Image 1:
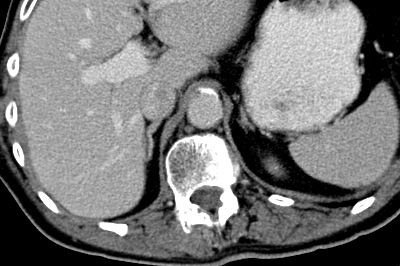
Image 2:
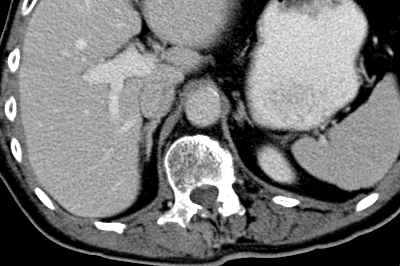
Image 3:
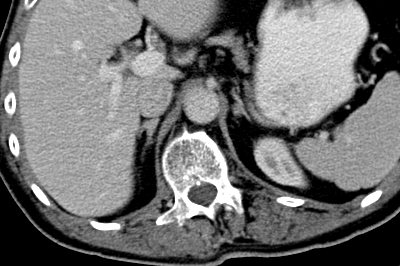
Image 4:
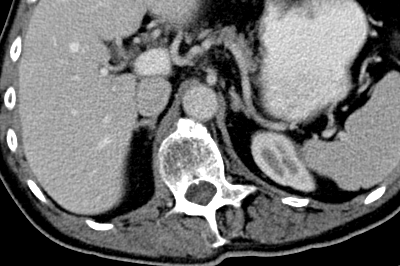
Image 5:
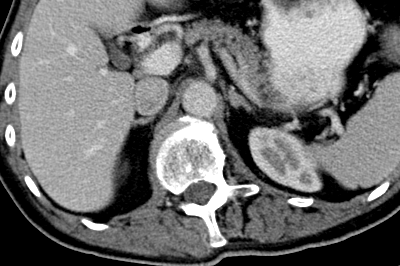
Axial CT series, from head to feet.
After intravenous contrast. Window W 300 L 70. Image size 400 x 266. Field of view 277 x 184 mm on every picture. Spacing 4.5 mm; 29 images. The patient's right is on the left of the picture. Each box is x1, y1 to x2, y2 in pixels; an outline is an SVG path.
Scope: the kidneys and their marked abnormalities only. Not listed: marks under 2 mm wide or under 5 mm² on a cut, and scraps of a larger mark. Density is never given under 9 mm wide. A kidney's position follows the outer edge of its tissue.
The left kidney comes into view on image 1. Image 5: left kidney x1=248 y1=126 x2=323 y2=194. Images 1 to 5: no focal lesion recorded.
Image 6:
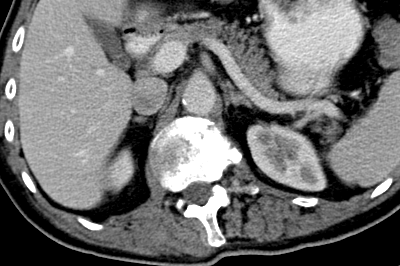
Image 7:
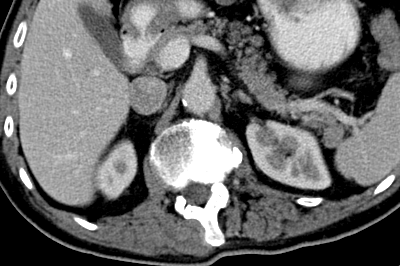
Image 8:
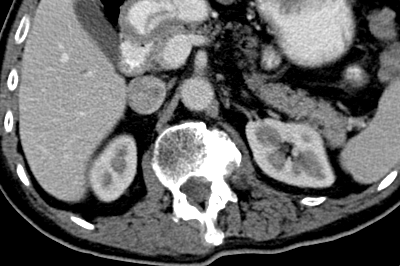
Right kidney: first seen on image 6. On image 6, right kidney x1=108 y1=149 x2=135 y2=191 and left kidney x1=245 y1=123 x2=328 y2=193. No focal lesion is marked on images 6 to 8.
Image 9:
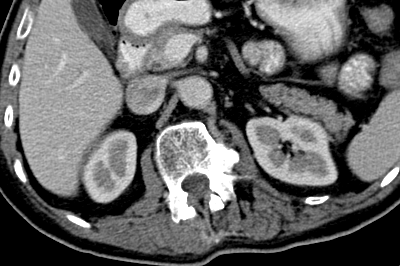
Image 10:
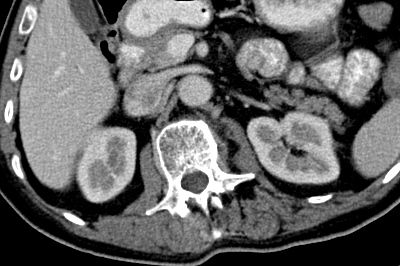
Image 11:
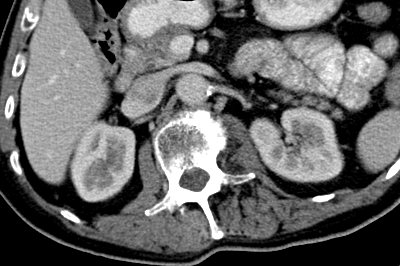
On image 10, right kidney x1=75 y1=126 x2=139 y2=205 and left kidney x1=246 y1=110 x2=343 y2=185. No focal lesion is marked on images 9 to 11.
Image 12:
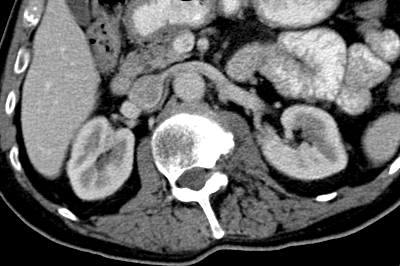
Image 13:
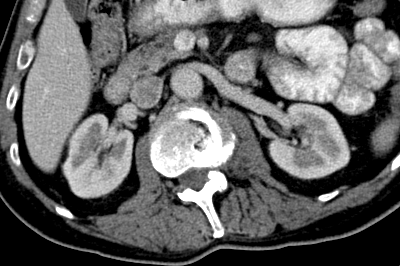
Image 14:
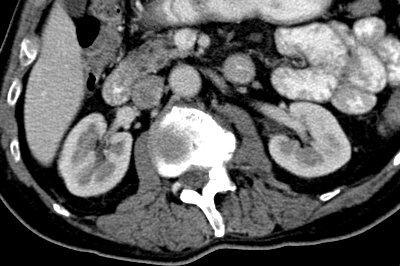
On image 13, right kidney x1=63 y1=113 x2=135 y2=199 and left kidney x1=268 y1=103 x2=351 y2=180. No focal lesion is marked on images 12 to 14.
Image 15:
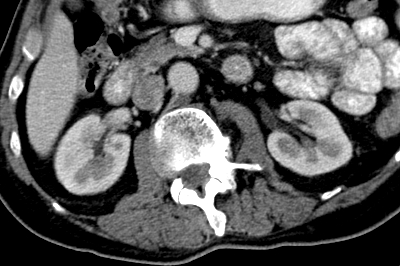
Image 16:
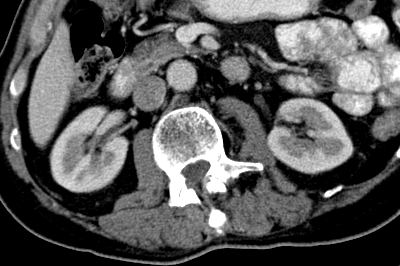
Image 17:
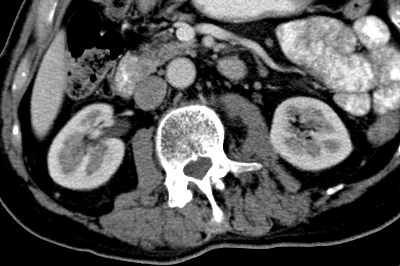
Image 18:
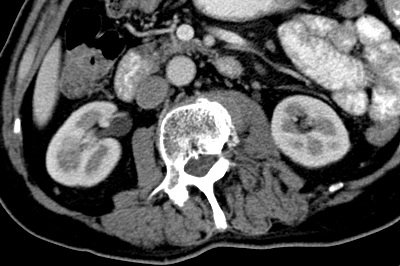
On image 16, right kidney x1=50 y1=105 x2=129 y2=194 and left kidney x1=267 y1=97 x2=355 y2=175. No focal lesion is marked on images 15 to 18.
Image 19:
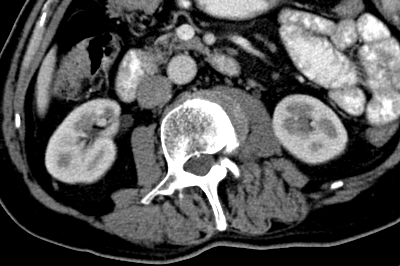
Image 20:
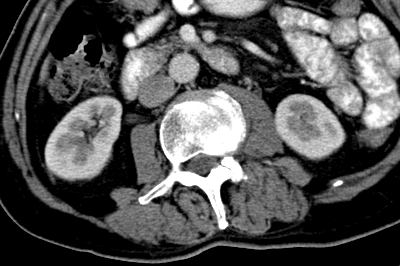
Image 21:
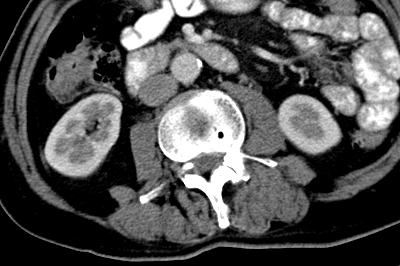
Image 20: right kidney x1=43 y1=95 x2=124 y2=181 and left kidney x1=274 y1=92 x2=345 y2=160. No focal lesion is marked on images 19 to 21.
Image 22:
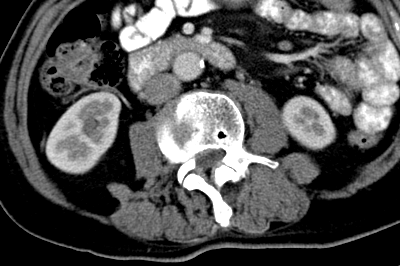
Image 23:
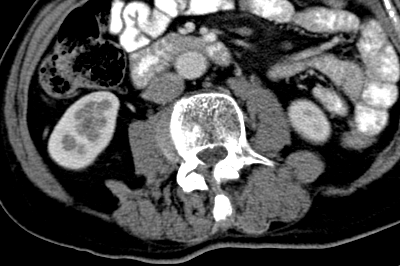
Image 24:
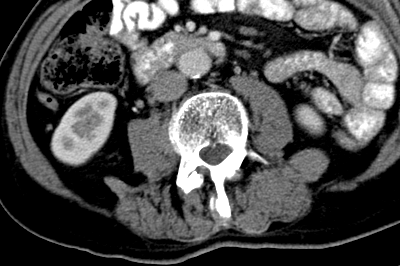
Image 22: right kidney x1=44 y1=91 x2=122 y2=174 and left kidney x1=281 y1=95 x2=337 y2=150. No focal lesion is marked on images 22 to 24. Left kidney: last seen on image 24.
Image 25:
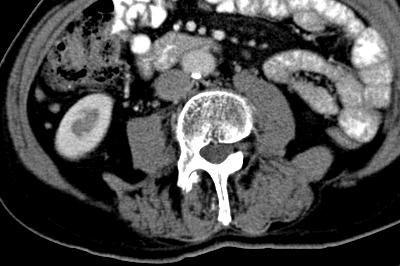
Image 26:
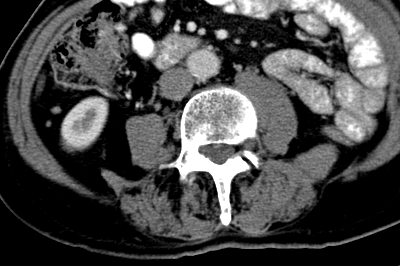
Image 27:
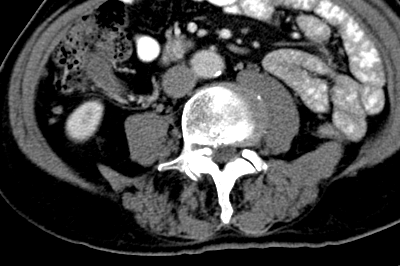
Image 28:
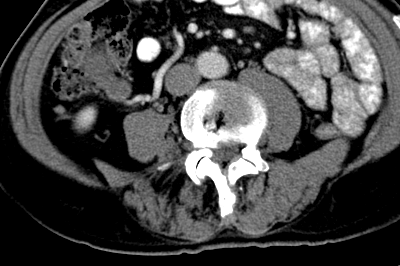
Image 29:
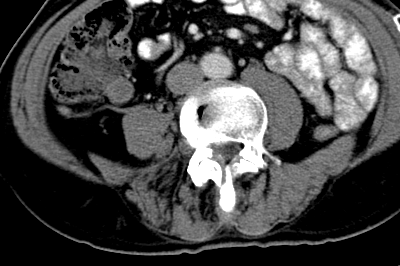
On image 28, right kidney x1=75 y1=107 x2=98 y2=131. No focal lesion is marked on images 25 to 29. Right kidney: last seen on image 28.
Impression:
Right kidney: about 11.5 cm long, about 150 mL of kidney tissue, no marked focal lesions.
The left kidney measures about 11.5 cm from pole to pole (tissue volume about 160 mL), with no marked focal lesions.